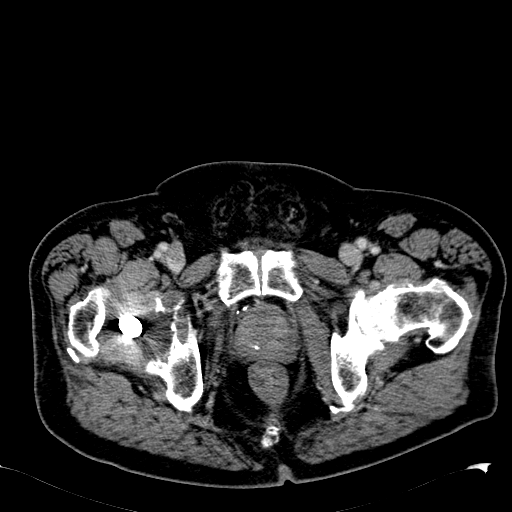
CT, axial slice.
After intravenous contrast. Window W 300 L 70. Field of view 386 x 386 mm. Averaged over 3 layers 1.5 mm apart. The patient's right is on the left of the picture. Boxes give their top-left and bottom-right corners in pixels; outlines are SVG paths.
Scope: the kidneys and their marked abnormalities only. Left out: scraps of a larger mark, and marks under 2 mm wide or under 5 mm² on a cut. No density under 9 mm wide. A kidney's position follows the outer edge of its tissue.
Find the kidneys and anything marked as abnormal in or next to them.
No kidney is on this slice, which lies about 16 cm below the level of the kidney.